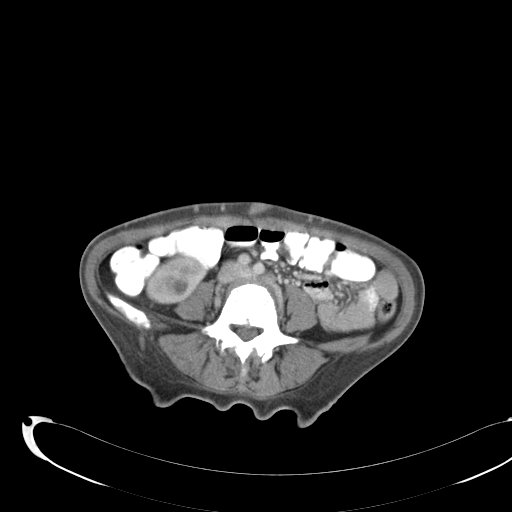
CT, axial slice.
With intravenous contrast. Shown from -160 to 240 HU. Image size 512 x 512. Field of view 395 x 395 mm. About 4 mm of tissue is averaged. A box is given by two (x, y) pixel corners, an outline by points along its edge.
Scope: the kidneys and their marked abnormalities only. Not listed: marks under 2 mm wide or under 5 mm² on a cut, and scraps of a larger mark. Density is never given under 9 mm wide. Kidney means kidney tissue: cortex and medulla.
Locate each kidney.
Right kidney (146, 257)-(207, 305), cut through its lower pole. No left kidney on this image.
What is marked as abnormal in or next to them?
The right kidney has a focal lesion of 10 by 10 mm, at (173, 279)-(188, 294); about 20 HU inside, near water density.